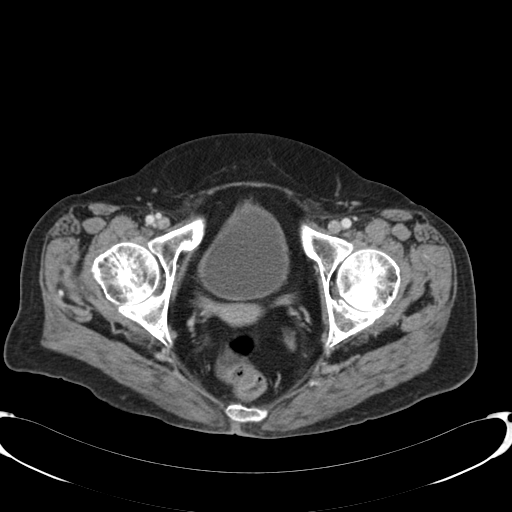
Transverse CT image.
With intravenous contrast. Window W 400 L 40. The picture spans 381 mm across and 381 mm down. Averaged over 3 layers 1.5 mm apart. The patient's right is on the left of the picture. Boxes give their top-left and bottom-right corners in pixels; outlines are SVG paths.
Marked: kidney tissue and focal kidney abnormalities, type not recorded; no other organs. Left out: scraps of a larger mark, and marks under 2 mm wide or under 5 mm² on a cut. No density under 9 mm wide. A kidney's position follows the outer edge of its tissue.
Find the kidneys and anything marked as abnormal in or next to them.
The slice lies below the level of the kidney, by roughly 13 cm; no kidney tissue is cut.